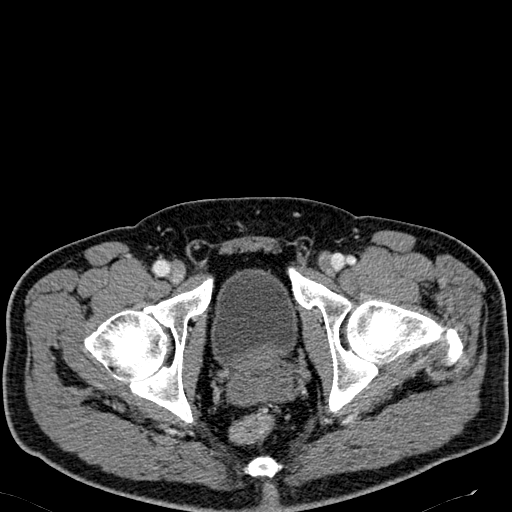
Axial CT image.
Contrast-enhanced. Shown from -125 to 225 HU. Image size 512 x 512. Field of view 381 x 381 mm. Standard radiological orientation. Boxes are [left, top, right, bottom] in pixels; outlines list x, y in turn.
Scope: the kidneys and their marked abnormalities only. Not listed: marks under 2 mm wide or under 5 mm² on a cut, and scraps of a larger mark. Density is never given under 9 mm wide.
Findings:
This slice is about 20 cm below the level of the kidneys and shows no kidney.